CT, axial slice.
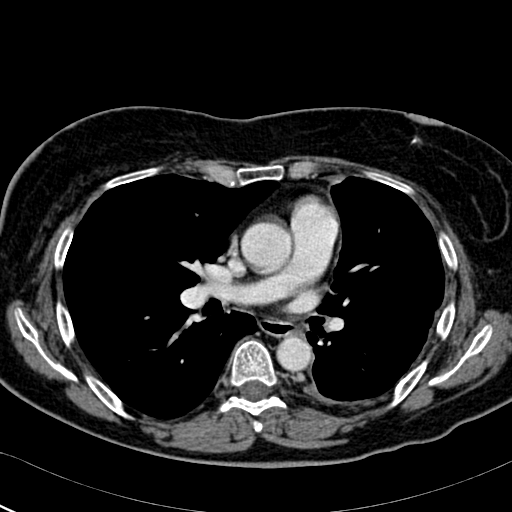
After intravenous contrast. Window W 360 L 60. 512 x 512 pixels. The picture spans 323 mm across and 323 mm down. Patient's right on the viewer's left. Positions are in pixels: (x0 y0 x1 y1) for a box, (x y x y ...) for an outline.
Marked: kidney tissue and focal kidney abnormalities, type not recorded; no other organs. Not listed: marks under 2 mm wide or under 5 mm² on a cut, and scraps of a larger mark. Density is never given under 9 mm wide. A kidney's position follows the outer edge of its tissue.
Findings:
This slice is roughly 14 cm above the level of the kidneys and shows no kidney.